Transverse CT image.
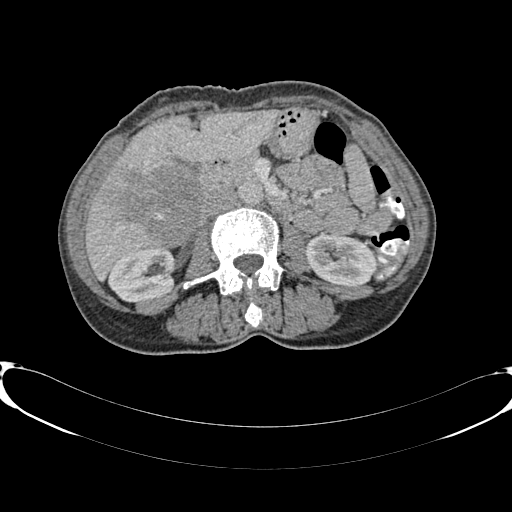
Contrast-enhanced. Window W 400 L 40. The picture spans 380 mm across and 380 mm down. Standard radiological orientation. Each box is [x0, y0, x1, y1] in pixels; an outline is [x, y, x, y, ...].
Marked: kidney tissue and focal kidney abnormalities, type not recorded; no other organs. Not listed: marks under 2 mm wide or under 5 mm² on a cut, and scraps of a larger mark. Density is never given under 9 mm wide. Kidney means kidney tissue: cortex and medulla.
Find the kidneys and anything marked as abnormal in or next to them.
The right renal parenchyma is at [106, 247, 177, 305]. Left kidney tissue: [304, 233, 378, 288], at the level of its lower pole.
No abnormality is recorded in either kidney on this cut.